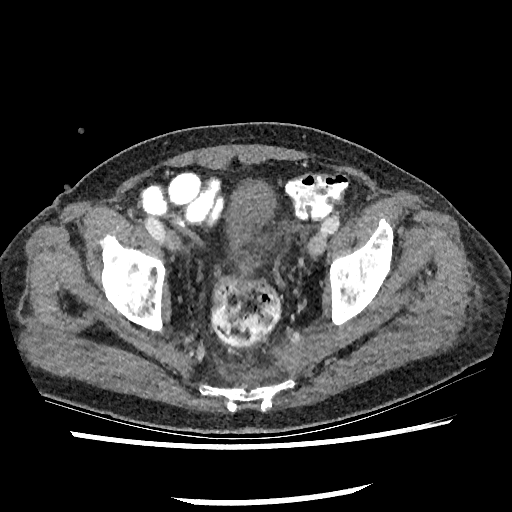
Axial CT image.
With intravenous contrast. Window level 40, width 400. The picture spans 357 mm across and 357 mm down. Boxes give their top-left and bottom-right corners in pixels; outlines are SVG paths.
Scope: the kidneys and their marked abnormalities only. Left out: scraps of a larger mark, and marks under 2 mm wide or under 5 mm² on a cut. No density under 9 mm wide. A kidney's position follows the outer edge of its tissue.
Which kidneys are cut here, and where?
This slice is roughly 8 cm below the level of the kidneys and shows no kidney.
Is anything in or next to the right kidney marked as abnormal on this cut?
No.
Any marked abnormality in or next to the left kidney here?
No.